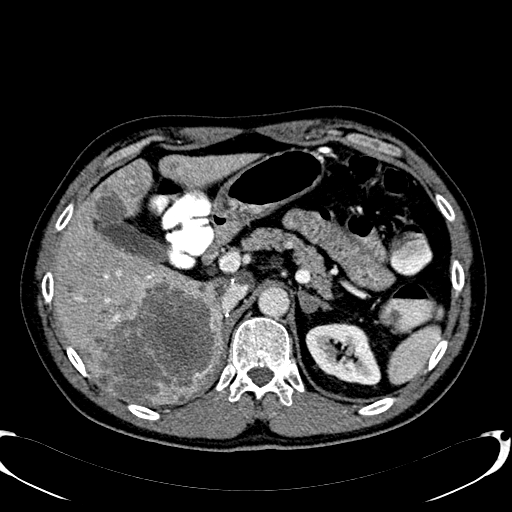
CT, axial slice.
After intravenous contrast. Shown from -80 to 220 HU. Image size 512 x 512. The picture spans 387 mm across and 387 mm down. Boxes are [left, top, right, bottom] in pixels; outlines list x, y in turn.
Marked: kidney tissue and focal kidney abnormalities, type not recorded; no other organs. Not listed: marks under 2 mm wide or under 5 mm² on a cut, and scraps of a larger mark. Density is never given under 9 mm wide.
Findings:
The right kidney is absent. Left kidney tissue: outline [328, 324, 356, 325, 357, 327, 363, 329, 365, 334, 368, 336, 370, 348, 372, 349, 378, 368, 380, 369, 380, 381, 377, 384, 366, 385, 360, 384, 359, 382, 349, 382, 340, 380, 339, 378, 332, 376, 331, 374, 325, 373, 320, 368, 316, 363, 314, 357, 311, 355, 310, 350, 308, 349, 306, 336, 312, 328], at the level of its upper pole.
The left kidney shows no marked focal abnormality here.